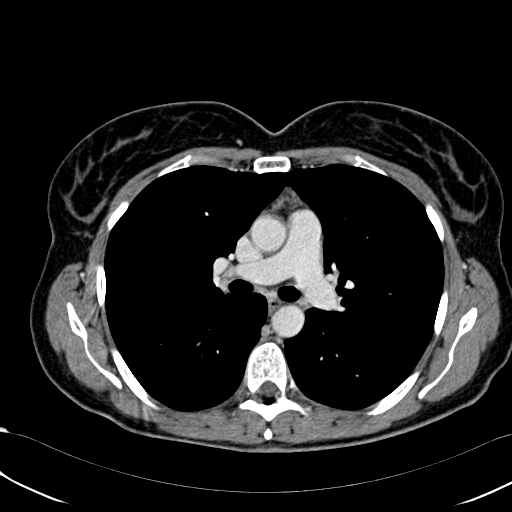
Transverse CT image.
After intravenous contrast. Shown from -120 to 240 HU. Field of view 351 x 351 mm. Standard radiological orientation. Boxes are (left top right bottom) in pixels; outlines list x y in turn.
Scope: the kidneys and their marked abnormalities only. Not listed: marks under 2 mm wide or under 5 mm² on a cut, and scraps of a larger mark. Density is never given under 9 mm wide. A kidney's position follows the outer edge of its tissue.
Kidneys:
The slice lies above the level of the kidneys, by about 13 cm; no kidney tissue is cut.